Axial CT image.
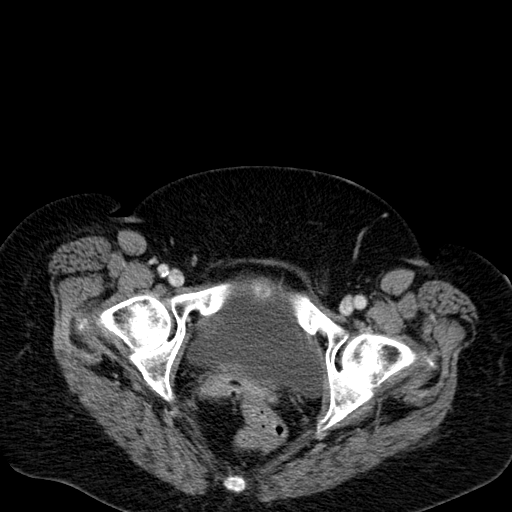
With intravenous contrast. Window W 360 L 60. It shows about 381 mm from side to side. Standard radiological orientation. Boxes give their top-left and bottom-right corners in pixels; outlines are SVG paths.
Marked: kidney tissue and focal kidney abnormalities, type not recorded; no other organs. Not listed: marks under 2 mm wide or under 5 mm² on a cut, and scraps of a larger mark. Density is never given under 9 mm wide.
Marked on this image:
No kidney is on this slice, which lies roughly 16 cm below the level of the kidneys.